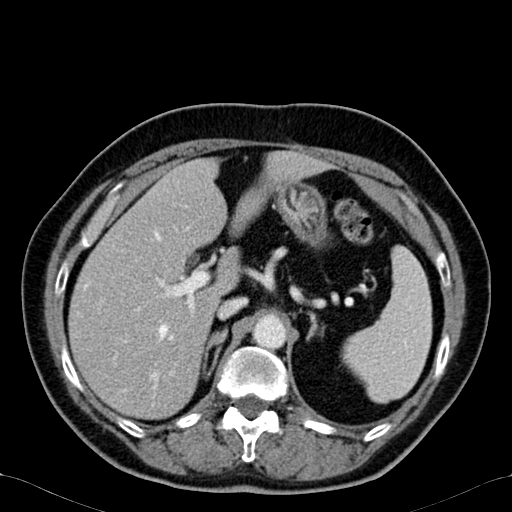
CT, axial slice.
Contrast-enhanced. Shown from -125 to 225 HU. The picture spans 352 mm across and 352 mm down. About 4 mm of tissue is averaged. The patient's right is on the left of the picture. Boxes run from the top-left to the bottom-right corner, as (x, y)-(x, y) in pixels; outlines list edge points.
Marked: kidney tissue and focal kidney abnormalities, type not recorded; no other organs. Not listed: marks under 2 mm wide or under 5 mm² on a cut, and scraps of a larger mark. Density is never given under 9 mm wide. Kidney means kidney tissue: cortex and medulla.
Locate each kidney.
The slice lies above the level of the kidney, by less than 3 cm; no kidney tissue is cut.
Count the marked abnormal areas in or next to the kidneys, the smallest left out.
None.